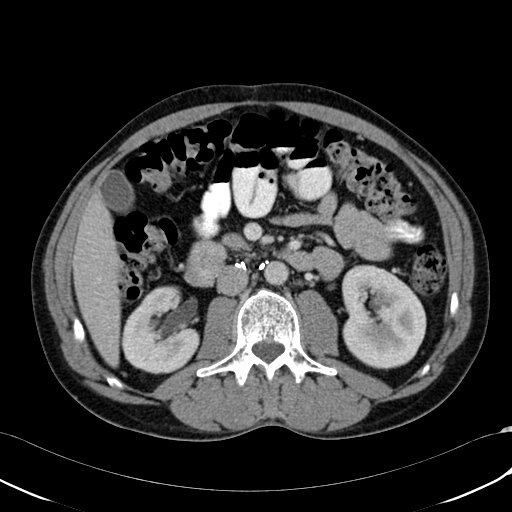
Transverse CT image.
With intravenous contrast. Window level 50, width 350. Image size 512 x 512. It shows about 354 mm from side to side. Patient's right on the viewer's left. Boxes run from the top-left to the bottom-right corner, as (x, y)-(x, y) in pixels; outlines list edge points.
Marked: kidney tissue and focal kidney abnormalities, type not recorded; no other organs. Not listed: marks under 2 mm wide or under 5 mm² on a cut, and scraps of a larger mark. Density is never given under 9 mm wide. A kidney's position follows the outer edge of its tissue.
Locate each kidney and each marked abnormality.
The right renal parenchyma is at (121, 284)-(201, 375); the slice crosses its mid portion. The left renal parenchyma is at (341, 264)-(429, 370).
No focal abnormality is marked in either kidney on this image.